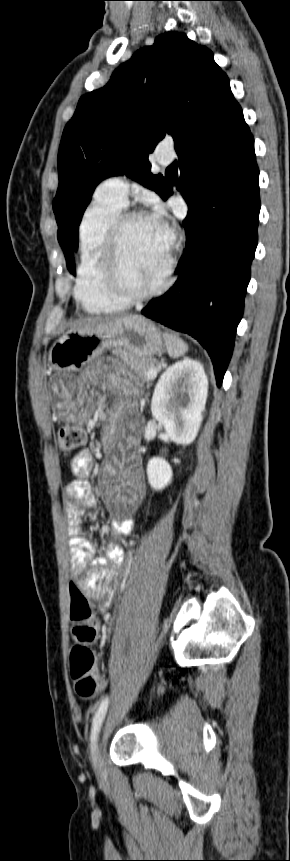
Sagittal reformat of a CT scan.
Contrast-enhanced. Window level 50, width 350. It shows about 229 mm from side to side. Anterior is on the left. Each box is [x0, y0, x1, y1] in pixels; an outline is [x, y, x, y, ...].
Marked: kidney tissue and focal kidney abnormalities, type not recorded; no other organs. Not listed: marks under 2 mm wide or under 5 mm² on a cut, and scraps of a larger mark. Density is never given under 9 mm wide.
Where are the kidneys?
Left kidney tissue: in two parts, outline [156, 457, 167, 461, 168, 465, 172, 469, 172, 476, 170, 480, 165, 487, 162, 489, 154, 489, 152, 487, 152, 483, 149, 479, 149, 474, 147, 472, 149, 461] and outline [185, 358, 191, 358, 199, 362, 204, 372, 207, 383, 207, 392, 205, 394, 207, 396, 205, 398, 204, 409, 201, 413, 203, 419, 193, 440, 188, 444, 175, 444, 165, 426, 160, 421, 158, 421, 152, 413, 151, 404, 153, 399, 153, 393, 156, 390, 157, 383, 164, 372, 177, 362].
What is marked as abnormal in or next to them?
12 x 12 mm abnormality of the left kidney, upper pole, at [174, 392, 191, 409]; mean about 30 HU, darker than the nearby kidney tissue (about 100 HU).
Left renal abnormality, at [200, 409, 208, 418]; seen only at its margin on this cut.